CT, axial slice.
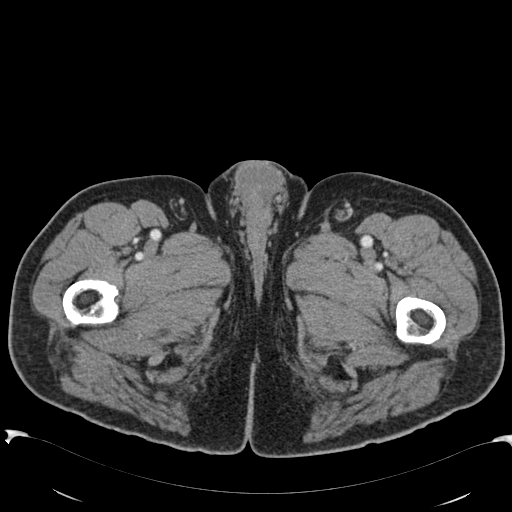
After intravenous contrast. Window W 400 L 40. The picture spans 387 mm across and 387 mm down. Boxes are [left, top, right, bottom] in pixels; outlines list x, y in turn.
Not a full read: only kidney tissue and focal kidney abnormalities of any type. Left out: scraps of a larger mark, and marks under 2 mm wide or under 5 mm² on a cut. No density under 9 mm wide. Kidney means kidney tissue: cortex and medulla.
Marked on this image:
No kidney is on this slice, which lies about 26 cm below the level of the kidneys.